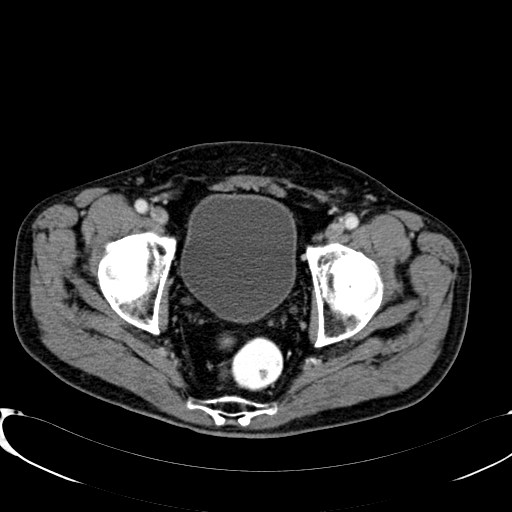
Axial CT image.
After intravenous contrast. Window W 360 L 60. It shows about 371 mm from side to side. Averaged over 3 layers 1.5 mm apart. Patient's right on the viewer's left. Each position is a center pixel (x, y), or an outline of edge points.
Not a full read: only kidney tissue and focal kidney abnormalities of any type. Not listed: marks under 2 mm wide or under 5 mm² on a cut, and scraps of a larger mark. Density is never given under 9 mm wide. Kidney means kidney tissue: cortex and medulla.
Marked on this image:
No kidney is on this slice, which lies roughly 16 cm below the level of the kidneys.